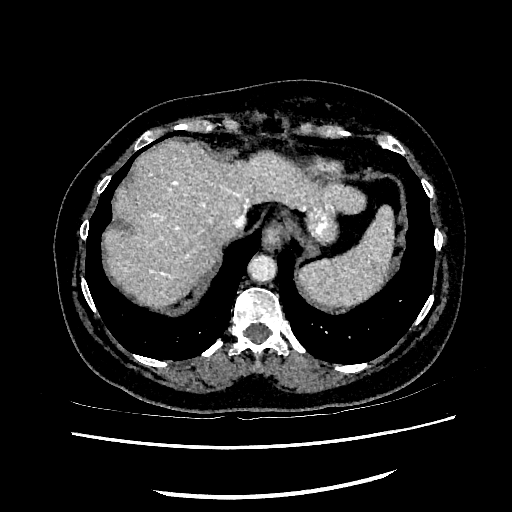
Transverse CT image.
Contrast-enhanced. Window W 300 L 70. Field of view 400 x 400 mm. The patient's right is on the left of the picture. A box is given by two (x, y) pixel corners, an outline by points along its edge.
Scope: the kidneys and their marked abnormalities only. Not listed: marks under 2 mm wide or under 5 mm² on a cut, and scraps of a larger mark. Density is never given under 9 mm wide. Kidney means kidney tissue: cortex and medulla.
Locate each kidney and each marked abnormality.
No kidney is on this slice, which lies less than 3 cm above the level of the kidneys.